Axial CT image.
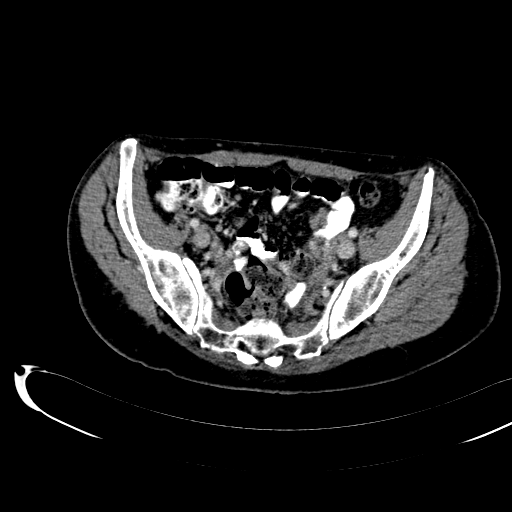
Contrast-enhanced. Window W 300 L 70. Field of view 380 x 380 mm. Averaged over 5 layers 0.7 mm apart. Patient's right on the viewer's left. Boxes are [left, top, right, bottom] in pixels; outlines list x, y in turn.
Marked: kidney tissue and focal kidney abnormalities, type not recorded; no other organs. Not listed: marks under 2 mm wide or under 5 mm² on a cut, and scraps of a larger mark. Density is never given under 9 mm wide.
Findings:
The slice lies below the level of the kidneys, by roughly 12 cm; no kidney tissue is cut.